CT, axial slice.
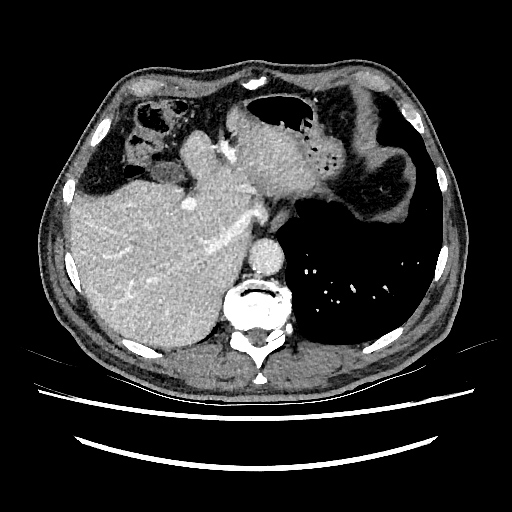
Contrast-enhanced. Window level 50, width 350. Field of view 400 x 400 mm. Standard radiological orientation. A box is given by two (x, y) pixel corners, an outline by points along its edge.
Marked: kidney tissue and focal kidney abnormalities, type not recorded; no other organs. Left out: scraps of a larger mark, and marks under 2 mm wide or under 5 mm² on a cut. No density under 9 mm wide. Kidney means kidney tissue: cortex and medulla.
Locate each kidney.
This slice is about 3 cm above the level of the kidneys and shows no kidney.
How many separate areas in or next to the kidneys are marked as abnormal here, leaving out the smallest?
None.